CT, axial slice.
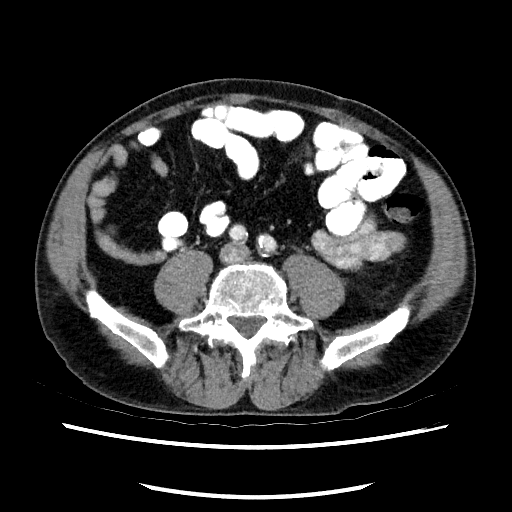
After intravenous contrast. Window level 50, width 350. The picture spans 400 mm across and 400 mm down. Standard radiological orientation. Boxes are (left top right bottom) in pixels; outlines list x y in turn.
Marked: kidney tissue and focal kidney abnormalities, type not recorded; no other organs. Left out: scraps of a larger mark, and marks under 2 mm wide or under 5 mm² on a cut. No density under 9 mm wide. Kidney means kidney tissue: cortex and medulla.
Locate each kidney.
This slice is about 4 cm below the level of the kidneys and shows no kidney.
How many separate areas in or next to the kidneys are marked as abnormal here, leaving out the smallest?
None.